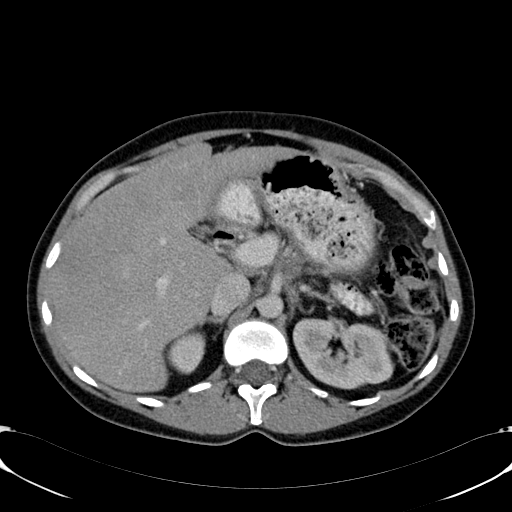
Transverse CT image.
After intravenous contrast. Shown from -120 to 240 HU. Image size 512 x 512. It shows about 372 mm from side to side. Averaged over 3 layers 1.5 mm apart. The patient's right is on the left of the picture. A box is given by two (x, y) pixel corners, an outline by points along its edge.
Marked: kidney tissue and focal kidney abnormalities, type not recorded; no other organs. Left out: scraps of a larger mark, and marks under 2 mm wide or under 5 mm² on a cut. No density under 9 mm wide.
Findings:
Right kidney tissue: (165, 331)-(208, 376), at the level of its upper pole. Left kidney tissue: (290, 317)-(395, 391).
No focal abnormality is recorded in either kidney on this cut.